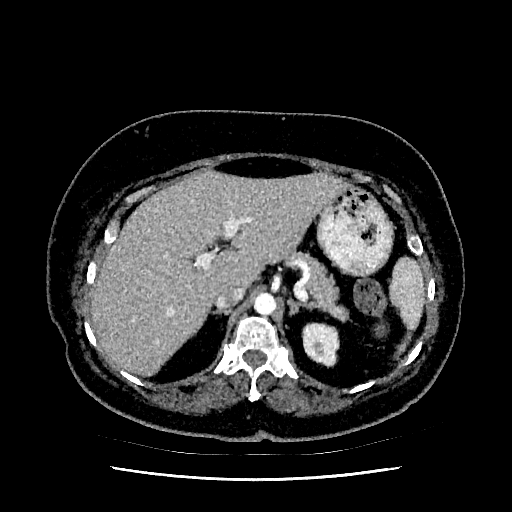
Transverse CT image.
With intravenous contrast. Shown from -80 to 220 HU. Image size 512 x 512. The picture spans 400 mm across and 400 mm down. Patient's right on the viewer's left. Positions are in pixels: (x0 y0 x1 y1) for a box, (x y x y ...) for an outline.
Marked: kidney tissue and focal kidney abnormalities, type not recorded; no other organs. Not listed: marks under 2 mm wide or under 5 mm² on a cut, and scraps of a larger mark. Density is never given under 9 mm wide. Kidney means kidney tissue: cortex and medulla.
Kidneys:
The right kidney ends at about this level. Left kidney tissue: (300 321 341 368); the slice crosses its upper pole.
The left kidney shows no marked focal lesion here.